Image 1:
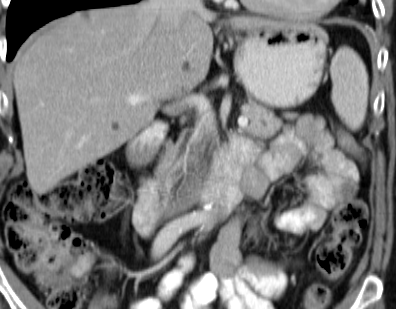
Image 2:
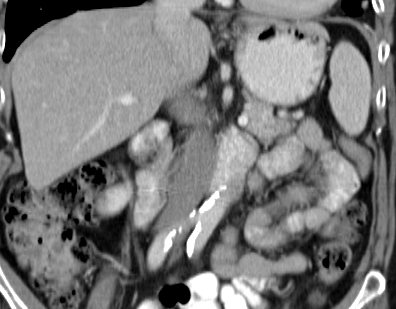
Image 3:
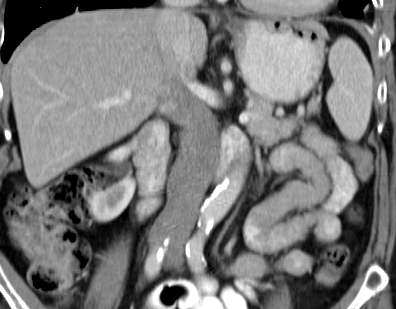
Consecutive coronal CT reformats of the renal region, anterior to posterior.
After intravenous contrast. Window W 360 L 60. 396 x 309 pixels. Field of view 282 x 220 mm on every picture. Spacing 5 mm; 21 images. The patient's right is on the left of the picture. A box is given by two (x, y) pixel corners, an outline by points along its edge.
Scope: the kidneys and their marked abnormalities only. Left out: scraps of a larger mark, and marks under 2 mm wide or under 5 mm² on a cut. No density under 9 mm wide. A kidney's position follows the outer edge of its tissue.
The right kidney comes into view on image 2. On image 3, right kidney (88, 173)-(137, 225).
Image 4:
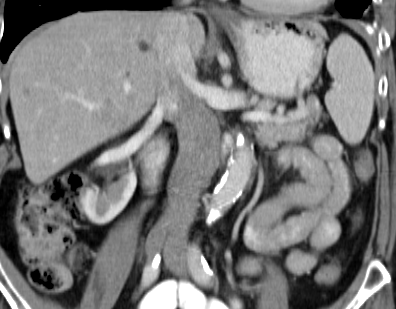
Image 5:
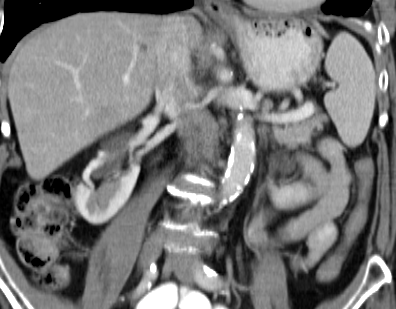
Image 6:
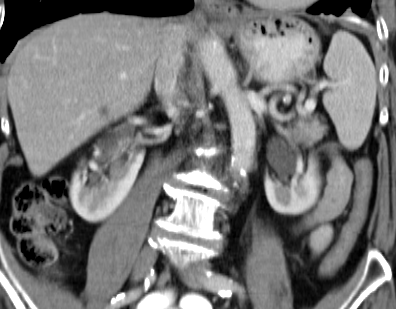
Left kidney: first seen on image 5. On image 4, right kidney (79, 167)-(138, 227).
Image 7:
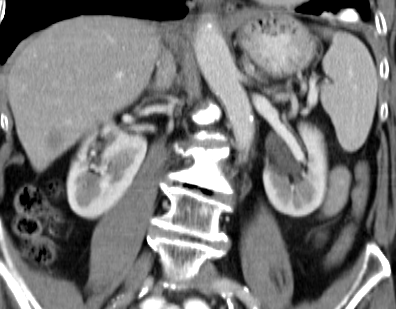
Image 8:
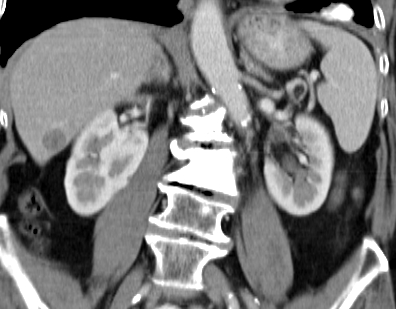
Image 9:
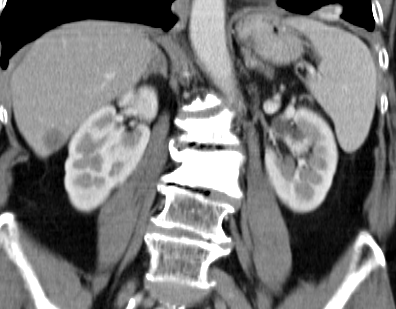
On image 7, right kidney (65, 120)-(149, 221) and left kidney (261, 123)-(328, 219). The right kidney has a focal lesion of 6 x 4 mm, anterolateral part, at the junction of the lower pole and mid portion, on image 7 at (73, 155)-(79, 162).
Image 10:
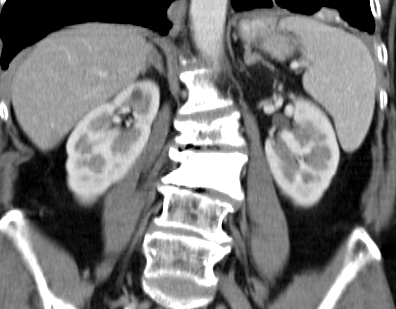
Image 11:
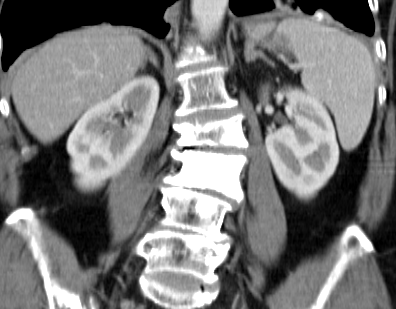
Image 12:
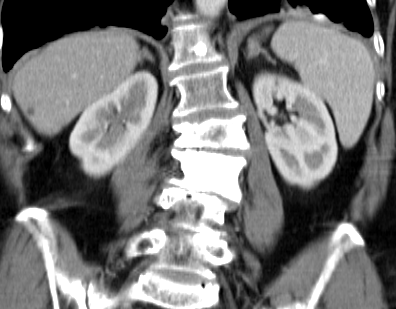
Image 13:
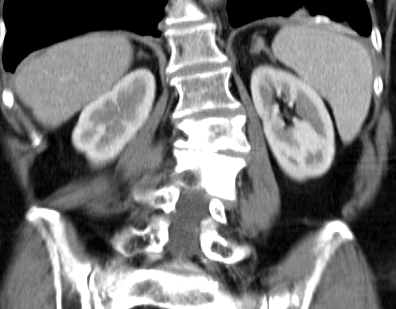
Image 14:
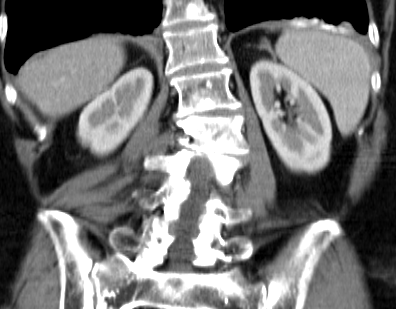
On image 12, right kidney (67, 70)-(159, 178) and left kidney (251, 73)-(339, 190). 8 x 8 mm focal lesion of the right kidney, anterior upper pole, on image 10 at (131, 89)-(143, 100).
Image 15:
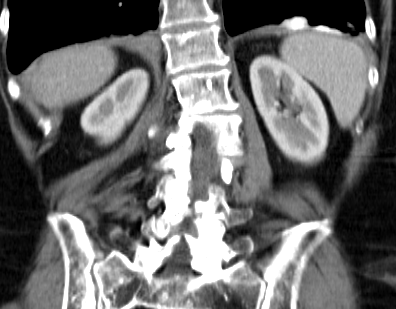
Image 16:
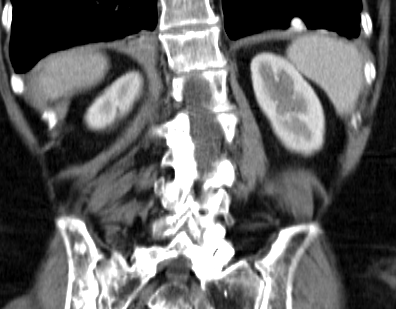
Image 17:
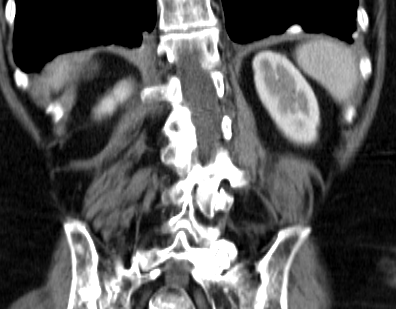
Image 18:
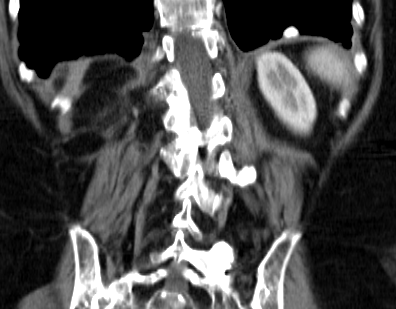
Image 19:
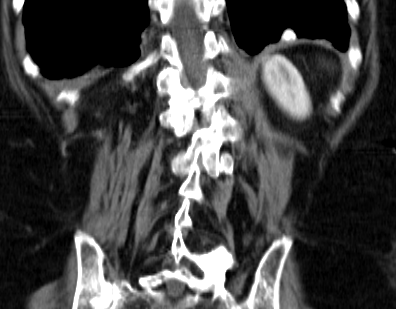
On image 15, right kidney (79, 65)-(150, 143) and left kidney (248, 54)-(331, 165). The right kidney has a focal lesion of 6 x 4 mm, posterior upper pole, seen on image 16, (116, 107)-(121, 115). Right kidney: last seen on image 17.
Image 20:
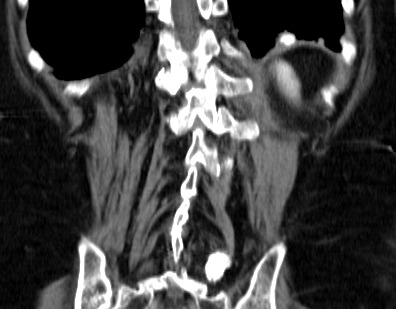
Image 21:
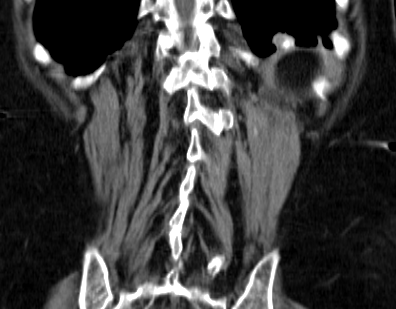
Images 20 to 21: no focal lesion recorded. Left kidney: last seen on image 20.
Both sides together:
The right kidney measures about 13 cm from pole to pole (tissue volume about 150 mL), with three marked focal lesions seen on these images.
The left kidney measures about 13.5 cm from pole to pole (tissue volume about 160 mL), with no marked focal lesions.